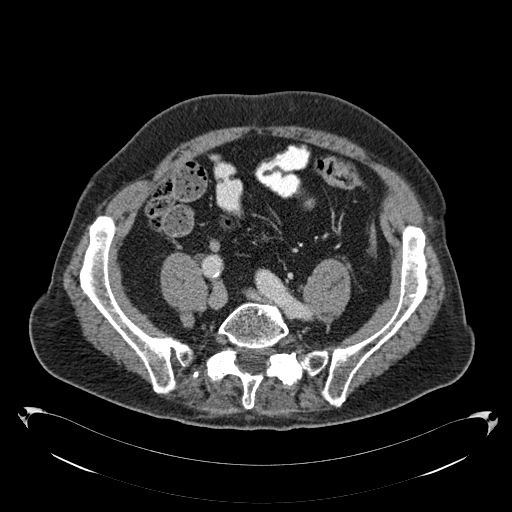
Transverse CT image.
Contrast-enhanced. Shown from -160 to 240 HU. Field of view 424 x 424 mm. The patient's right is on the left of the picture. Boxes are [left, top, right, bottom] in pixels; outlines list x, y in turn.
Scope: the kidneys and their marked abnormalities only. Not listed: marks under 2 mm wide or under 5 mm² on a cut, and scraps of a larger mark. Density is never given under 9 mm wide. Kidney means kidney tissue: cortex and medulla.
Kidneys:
The slice lies below the level of the kidney, by about 6 cm; no kidney tissue is cut.